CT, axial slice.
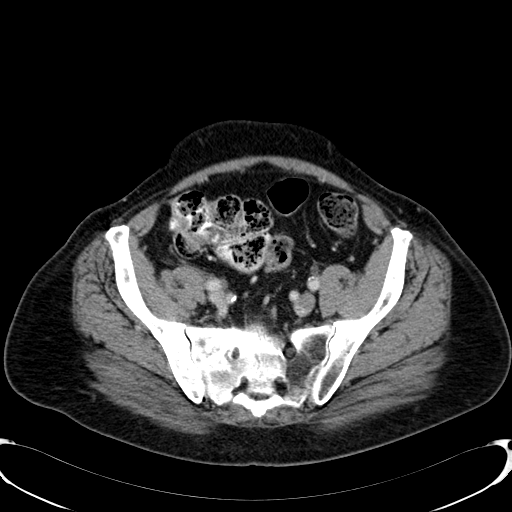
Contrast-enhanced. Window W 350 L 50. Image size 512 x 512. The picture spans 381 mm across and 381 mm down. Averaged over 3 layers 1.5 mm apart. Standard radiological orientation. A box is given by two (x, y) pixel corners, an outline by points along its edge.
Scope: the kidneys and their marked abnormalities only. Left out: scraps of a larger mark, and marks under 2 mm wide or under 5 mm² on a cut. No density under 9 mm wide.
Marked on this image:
No kidney is on this slice, which lies about 10 cm below the level of the kidneys.